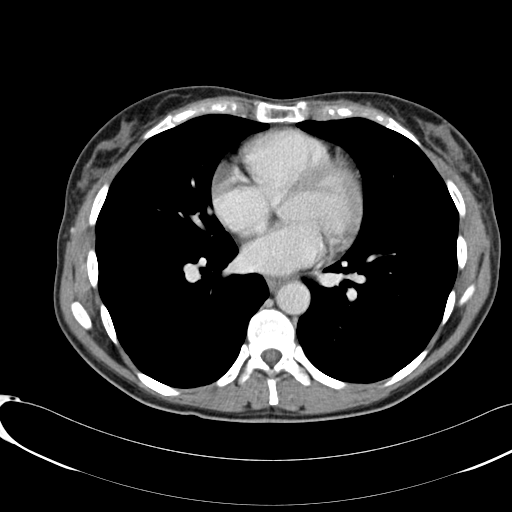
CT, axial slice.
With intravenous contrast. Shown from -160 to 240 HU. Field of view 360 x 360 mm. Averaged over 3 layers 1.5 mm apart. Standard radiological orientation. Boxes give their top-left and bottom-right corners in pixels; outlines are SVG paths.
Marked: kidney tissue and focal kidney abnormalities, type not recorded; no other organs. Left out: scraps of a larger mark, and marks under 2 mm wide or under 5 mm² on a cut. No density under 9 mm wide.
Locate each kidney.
This slice is roughly 8 cm above the level of the kidneys and shows no kidney.
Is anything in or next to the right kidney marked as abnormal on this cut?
No.
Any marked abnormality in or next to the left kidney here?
No.